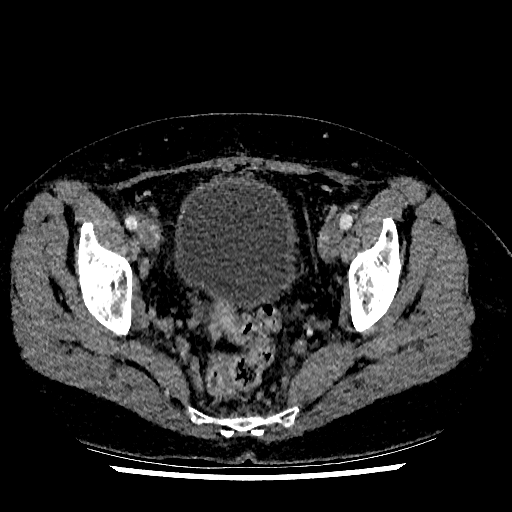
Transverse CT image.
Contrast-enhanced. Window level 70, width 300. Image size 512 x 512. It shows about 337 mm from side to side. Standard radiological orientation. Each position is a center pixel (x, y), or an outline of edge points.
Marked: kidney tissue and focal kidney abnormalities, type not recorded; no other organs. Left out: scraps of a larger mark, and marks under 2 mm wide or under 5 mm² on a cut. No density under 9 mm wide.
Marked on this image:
The slice lies below the level of the kidneys, by roughly 14 cm; no kidney tissue is cut.